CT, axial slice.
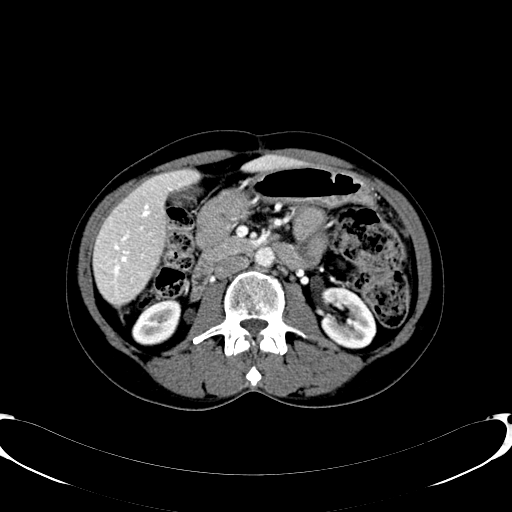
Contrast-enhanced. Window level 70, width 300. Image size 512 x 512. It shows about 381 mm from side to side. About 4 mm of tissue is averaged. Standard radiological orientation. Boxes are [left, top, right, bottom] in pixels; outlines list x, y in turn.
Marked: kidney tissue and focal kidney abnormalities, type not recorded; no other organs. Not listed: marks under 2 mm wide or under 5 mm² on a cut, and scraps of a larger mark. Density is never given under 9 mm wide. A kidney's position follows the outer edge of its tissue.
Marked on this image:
Right kidney tissue: [130, 298, 182, 347]; the slice crosses its lower pole. The left renal parenchyma is at [319, 286, 378, 350].
No focal abnormality is recorded in either kidney on this cut.